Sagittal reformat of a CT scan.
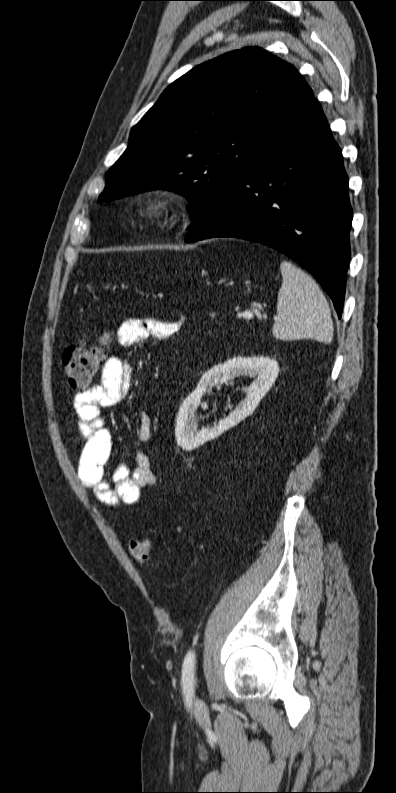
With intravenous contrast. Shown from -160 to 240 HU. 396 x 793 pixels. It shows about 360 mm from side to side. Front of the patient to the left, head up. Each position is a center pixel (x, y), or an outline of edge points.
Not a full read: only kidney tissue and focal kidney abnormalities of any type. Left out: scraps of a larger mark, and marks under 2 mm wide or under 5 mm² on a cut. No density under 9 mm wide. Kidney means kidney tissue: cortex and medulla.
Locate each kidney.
Left kidney tissue: outline (235, 356) (241, 356) (243, 358) (249, 358) (251, 356) (264, 356) (266, 358) (276, 361) (280, 366) (277, 379) (266, 393) (265, 397) (261, 400) (260, 404) (252, 415) (247, 417) (226, 432) (224, 432) (215, 440) (211, 440) (191, 452) (183, 450) (175, 438) (177, 414) (183, 401) (195, 388) (199, 383) (201, 377) (207, 371) (214, 366) (223, 363).
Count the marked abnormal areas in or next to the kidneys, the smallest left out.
None.
The left kidney shows no marked focal lesion here.